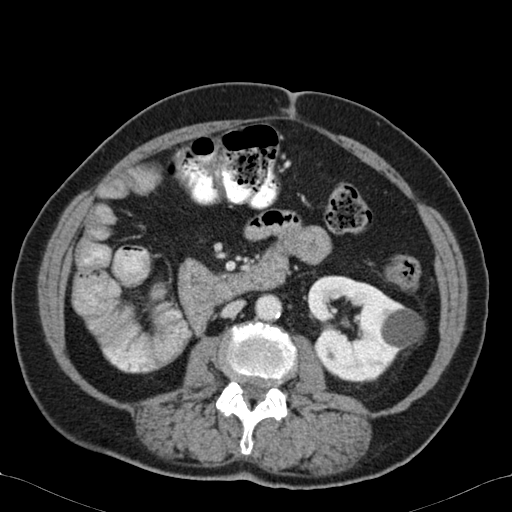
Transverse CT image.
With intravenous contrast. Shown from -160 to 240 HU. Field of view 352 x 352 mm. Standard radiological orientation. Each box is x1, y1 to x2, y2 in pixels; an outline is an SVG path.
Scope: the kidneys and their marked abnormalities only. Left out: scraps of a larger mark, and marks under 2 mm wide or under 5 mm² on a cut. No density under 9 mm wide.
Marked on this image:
The right renal fossa holds no kidney. Left kidney tissue: outline M328 276H344L357 282L370 284L380 289L403 308L389 314L384 321L381 330L383 339L391 346L396 347L400 350L384 372L374 380L354 382L338 378L330 373L317 357L316 341L321 334L323 328L334 327L340 333L352 341L359 338L361 336L362 331L361 311L353 306L352 303L345 298L332 300L329 303L328 308L331 313V319H326L321 321L313 314L311 308L308 305V294L311 288L320 279Z, cut through its interpolar region.
The left kidney has a focal lesion of 6 by 5 mm, posteromedial part, at x1=326 y1=351 x2=336 y2=360. Focal lesion of the left kidney, lateral part, 30 by 27 mm, at x1=380 y1=306 x2=425 y2=351; attenuation near 5 HU, close to water in density.